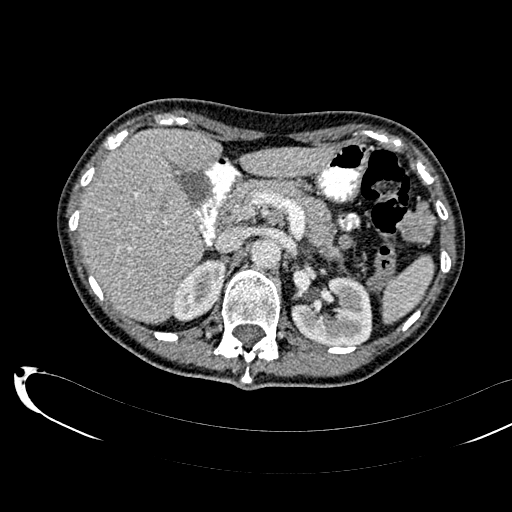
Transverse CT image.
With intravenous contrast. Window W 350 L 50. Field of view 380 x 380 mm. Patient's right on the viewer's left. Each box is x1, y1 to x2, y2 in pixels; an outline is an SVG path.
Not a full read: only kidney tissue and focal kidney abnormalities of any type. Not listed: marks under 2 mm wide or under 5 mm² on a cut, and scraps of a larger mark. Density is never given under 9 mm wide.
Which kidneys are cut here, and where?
Right kidney tissue: outline M209 260L214 261L215 263H221L225 267V276L223 279L220 294L214 301L212 307L206 313L199 315L198 317H195L193 320L179 321L175 317L171 306V300L174 297L175 291L177 290L179 283L197 265H200L205 261Z, cut through its upper pole. Left kidney tissue: outline M335 278L356 280L368 292L372 310V333L367 338L368 340L360 344H355L351 346L323 345L320 342L310 340L309 338L305 337L300 333L298 328L295 326L294 320L292 319V309L296 305L310 306L312 309L318 310L320 314L325 315L326 317H334L337 314L338 307L340 306V299L330 291L329 280Z, at the level of its mid portion.
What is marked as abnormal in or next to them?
No abnormality is recorded in either kidney on this cut.